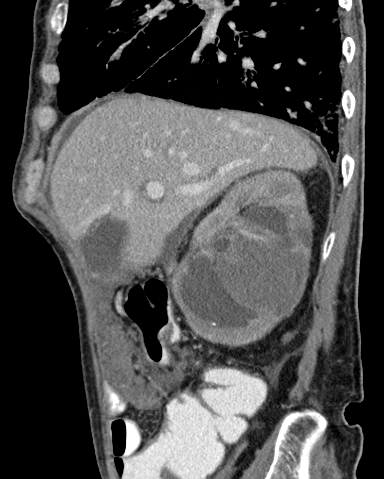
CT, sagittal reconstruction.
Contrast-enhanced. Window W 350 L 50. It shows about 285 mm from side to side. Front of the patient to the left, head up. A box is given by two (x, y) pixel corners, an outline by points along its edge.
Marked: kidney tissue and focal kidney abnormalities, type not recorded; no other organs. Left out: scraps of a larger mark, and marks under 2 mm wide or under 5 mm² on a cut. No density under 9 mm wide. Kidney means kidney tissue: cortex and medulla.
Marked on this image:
Right kidney tissue: in five parts, outline (184, 259) (188, 259) (189, 263) (187, 273) (181, 281) (181, 302) (178, 303) (176, 300) (176, 296) (173, 289) (172, 275) (170, 273) (170, 268) (173, 262) (179, 262), outline (264, 306) (269, 306) (277, 312) (283, 311) (290, 307) (293, 308) (276, 322) (264, 336) (246, 345) (228, 345) (218, 342) (212, 342) (197, 336) (189, 326) (184, 314) (185, 307) (196, 319) (207, 319) (209, 321) (213, 321) (219, 324) (223, 328) (232, 329) (250, 326) (252, 324) (251, 319) (255, 317) (256, 313) (254, 309), outline (274, 170) (287, 172) (297, 180) (301, 192) (305, 198) (306, 206) (312, 219) (312, 228) (298, 227) (288, 230) (288, 223) (290, 220) (286, 216) (276, 209) (258, 201) (243, 208) (238, 213) (237, 218) (229, 224) (225, 232) (211, 244) (203, 249) (199, 249) (198, 247) (194, 249) (196, 228) (207, 214) (217, 206) (229, 191) (238, 183) (249, 177), outline (251, 227) (259, 227) (266, 230) (276, 231) (277, 233) (267, 235) (259, 235) (255, 237) (237, 237) (239, 230) (243, 228) (250, 228) and (295, 236)-(314, 261).
| Finding | Site and notes | Size | Density | Location |
|---|---|---|---|---|
| focal abnormality, right kidney | posterior part | 78 x 65 mm | average density 30 HU | outline (297, 227) (311, 228) (310, 239) (298, 250) (310, 261) (310, 265) (305, 272) (304, 288) (300, 300) (289, 309) (281, 312) (276, 312) (268, 306) (254, 309) (250, 305) (242, 304) (234, 300) (232, 295) (221, 284) (220, 277) (216, 267) (216, 261) (232, 248) (238, 237) (254, 237) (258, 235) (283, 233) |